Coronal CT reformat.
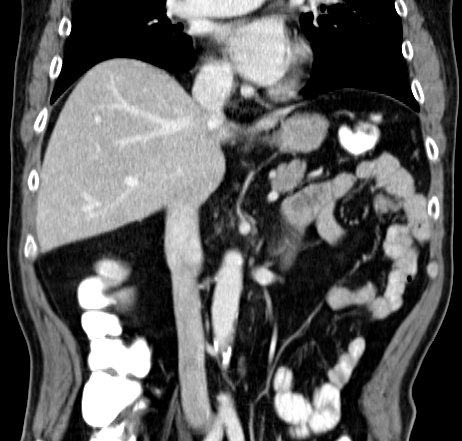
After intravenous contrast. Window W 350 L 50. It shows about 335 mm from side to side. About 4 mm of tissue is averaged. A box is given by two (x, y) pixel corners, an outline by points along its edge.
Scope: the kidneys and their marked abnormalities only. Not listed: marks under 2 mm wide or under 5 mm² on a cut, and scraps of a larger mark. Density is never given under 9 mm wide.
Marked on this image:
Right kidney tissue: in two parts, outline (117, 267) (120, 267) (122, 269) (124, 269) (125, 271) (127, 271) (127, 276) (123, 278) (117, 285) (114, 286) (105, 285) (102, 281) (102, 277) (106, 273) (111, 271) (112, 269) (115, 269) and (113, 288)-(133, 306). The left kidney is not seen on this cut.
No focal abnormality is marked in the right kidney on this image.